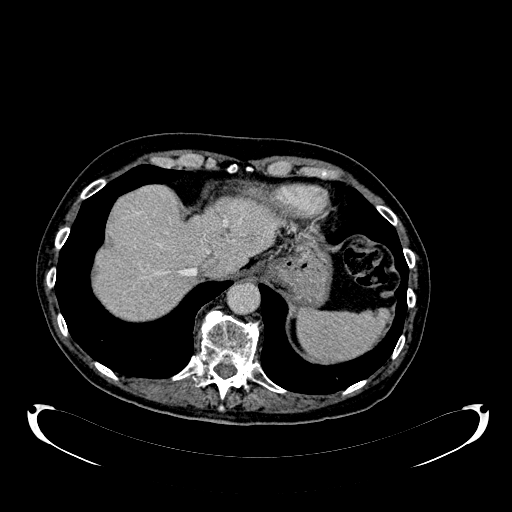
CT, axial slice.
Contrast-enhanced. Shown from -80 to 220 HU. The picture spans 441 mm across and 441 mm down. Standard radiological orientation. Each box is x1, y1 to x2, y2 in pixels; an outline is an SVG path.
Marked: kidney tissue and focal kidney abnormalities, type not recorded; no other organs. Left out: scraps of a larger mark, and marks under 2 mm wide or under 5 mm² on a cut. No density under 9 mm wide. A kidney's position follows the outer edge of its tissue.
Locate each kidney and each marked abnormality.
No kidney is on this slice, which lies less than 3 cm above the level of the kidneys.